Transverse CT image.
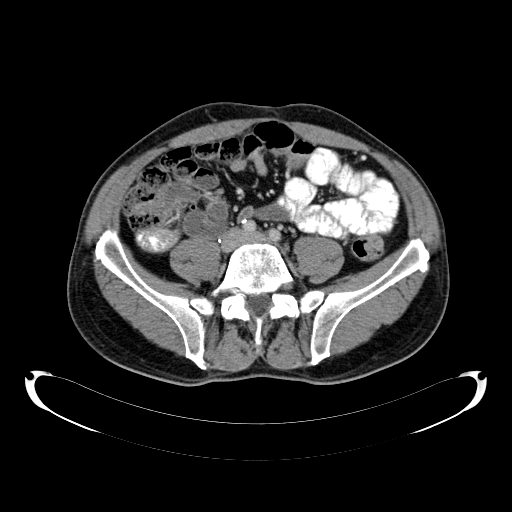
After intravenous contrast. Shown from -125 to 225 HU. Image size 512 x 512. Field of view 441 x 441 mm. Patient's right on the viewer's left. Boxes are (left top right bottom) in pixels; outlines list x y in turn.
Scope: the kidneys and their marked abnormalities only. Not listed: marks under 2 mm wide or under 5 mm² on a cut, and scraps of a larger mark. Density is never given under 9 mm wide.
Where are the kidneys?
No kidney is on this slice, which lies about 3 cm below the level of the kidneys.
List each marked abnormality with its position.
None.